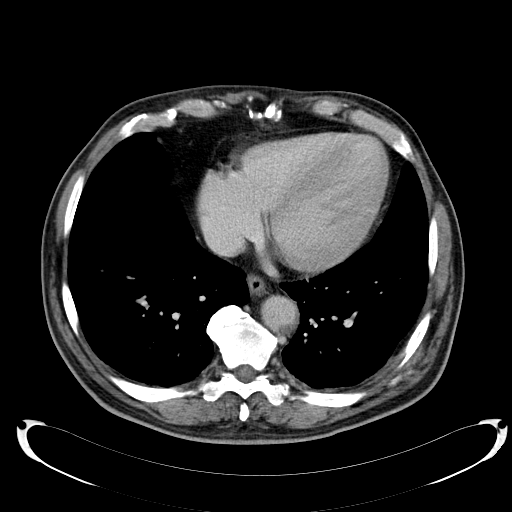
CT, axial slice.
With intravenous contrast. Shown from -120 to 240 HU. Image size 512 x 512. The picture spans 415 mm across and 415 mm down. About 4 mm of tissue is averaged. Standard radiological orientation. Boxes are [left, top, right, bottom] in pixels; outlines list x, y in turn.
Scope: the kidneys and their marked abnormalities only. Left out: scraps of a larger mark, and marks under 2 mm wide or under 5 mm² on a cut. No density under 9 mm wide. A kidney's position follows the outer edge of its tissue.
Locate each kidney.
The slice lies above the level of the kidneys, by roughly 10 cm; no kidney tissue is cut.
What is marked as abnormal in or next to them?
None.